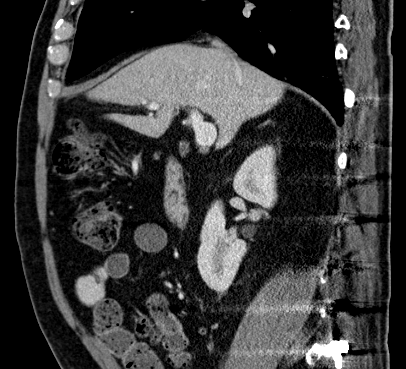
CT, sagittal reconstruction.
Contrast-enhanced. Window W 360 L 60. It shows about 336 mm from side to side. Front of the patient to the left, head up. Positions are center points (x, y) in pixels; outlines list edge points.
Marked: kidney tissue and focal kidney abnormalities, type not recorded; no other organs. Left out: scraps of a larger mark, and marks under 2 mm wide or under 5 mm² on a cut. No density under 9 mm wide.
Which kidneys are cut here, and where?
Right kidney tissue: in two parts, outline (214, 205) (220, 205) (223, 208) (223, 214) (225, 218) (225, 229) (228, 233) (233, 239) (236, 236) (245, 242) (244, 254) (239, 263) (233, 281) (230, 287) (221, 293) (214, 291) (208, 286) (201, 275) (197, 262) (198, 250) (202, 240) (205, 222) (210, 208) and outline (267, 147) (273, 148) (276, 154) (273, 163) (275, 169) (276, 197) (273, 204) (269, 208) (258, 205) (256, 203) (252, 203) (247, 200) (241, 196) (234, 187) (234, 179) (237, 171) (247, 158) (254, 152).
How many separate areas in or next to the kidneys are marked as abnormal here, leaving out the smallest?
None.
The right kidney shows no marked lesion here.